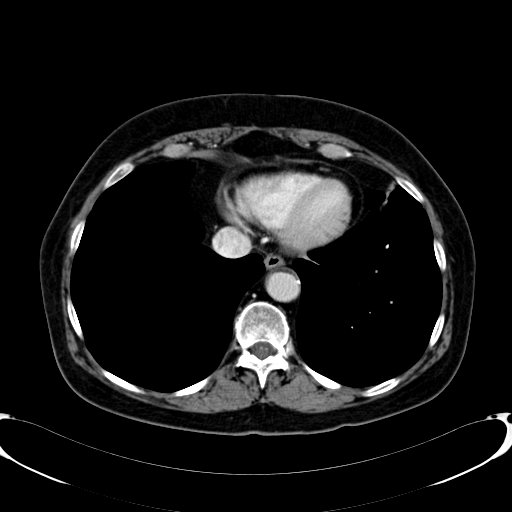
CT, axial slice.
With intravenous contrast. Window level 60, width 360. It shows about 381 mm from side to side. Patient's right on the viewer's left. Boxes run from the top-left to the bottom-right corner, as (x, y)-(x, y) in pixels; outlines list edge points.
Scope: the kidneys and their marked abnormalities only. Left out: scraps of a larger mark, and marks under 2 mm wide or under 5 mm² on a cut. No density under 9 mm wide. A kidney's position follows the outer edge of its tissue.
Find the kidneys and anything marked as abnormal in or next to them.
No kidney is on this slice, which lies roughly 4 cm above the level of the kidney.